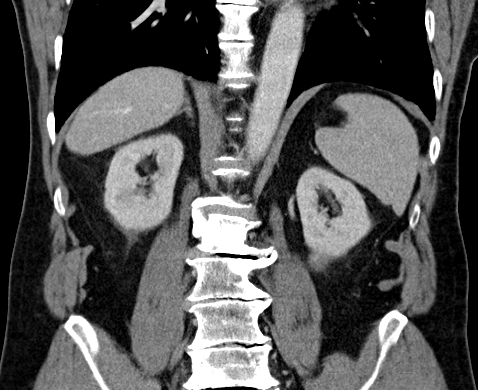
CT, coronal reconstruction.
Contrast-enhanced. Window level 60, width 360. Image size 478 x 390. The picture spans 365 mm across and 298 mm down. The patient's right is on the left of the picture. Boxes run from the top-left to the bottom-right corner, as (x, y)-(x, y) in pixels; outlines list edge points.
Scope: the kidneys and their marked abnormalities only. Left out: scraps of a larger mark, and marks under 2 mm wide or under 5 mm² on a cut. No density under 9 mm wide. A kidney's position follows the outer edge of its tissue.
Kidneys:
The right renal parenchyma is at (103, 132)-(185, 235). Left kidney tissue: outline (312, 166) (324, 168) (336, 174) (339, 177) (349, 181) (361, 193) (370, 219) (370, 230) (367, 235) (344, 255) (331, 261) (328, 261) (324, 255) (313, 255) (311, 253) (304, 236) (302, 219) (300, 216) (299, 206) (296, 198) (296, 188) (298, 186) (300, 177) (307, 169).
Left renal lesion, at (308, 254)-(328, 271); seen only at its margin on this cut.
No focal abnormality is marked in the right kidney on this image.